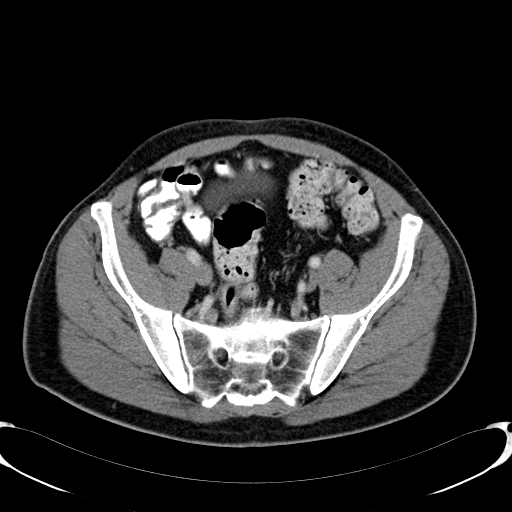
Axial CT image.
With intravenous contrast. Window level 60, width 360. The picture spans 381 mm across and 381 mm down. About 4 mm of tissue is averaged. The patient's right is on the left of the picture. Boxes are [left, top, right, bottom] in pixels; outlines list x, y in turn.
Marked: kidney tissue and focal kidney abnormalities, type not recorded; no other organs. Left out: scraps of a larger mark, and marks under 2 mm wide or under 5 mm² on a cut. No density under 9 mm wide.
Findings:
No kidney is on this slice, which lies roughly 12 cm below the level of the kidneys.